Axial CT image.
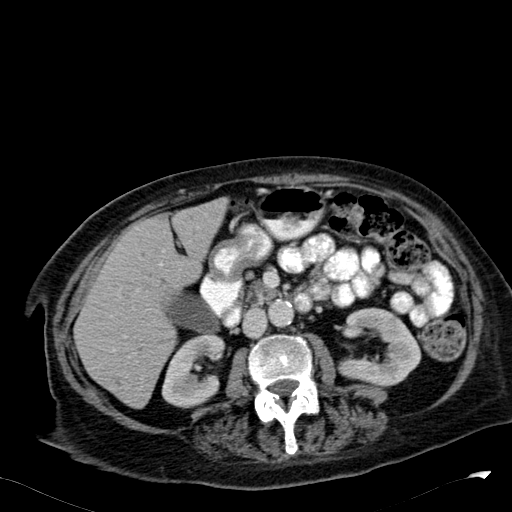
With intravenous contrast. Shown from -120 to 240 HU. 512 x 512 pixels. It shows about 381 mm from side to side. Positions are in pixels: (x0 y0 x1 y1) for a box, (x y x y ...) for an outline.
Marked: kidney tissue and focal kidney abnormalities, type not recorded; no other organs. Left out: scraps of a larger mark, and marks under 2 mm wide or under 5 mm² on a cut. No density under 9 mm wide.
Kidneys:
The right renal parenchyma is at (160 333 226 410). Left kidney (337 307 423 389), cut through its middle third.
No focal abnormality is marked in the right kidney on this image.